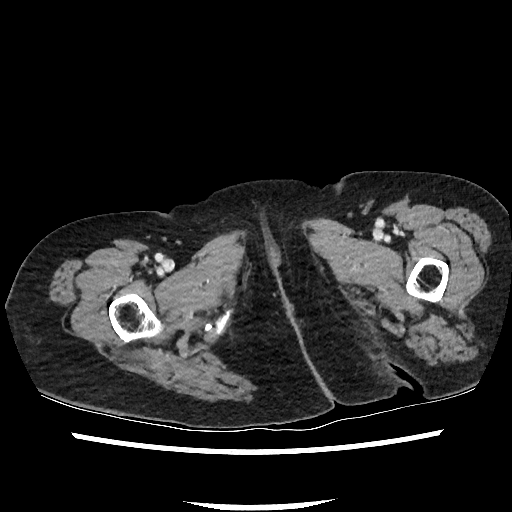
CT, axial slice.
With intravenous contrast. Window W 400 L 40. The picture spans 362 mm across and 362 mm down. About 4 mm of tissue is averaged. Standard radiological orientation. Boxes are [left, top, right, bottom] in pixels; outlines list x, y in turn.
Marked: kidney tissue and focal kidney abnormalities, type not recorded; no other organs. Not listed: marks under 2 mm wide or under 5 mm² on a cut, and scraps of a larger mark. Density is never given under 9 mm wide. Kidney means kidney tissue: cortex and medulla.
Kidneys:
This slice is about 22 cm below the level of the kidneys and shows no kidney.